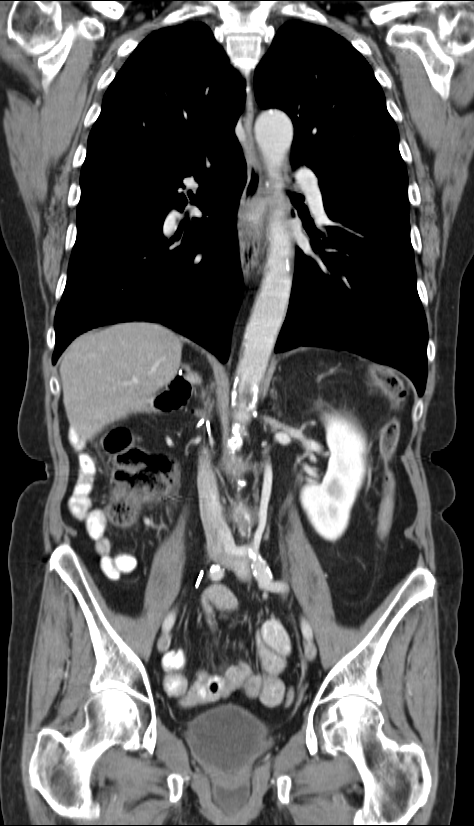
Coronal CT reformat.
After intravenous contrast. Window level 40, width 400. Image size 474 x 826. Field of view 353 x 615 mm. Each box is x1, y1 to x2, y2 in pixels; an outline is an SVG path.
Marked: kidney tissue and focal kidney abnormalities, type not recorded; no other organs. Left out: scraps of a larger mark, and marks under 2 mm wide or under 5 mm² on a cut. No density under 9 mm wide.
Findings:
No right kidney on this image. Left kidney tissue: x1=299 y1=411 x2=368 y2=544.
The left kidney shows no marked abnormality here.